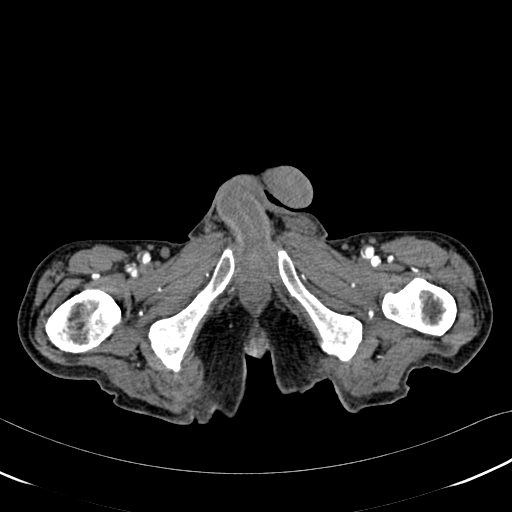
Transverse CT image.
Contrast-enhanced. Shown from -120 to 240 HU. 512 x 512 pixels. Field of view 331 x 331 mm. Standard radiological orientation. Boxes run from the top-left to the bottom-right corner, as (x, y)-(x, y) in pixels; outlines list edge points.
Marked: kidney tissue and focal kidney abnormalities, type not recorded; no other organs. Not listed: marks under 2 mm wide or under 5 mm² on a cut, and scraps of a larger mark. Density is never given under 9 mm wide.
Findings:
No kidney is on this slice, which lies roughly 24 cm below the level of the kidneys.